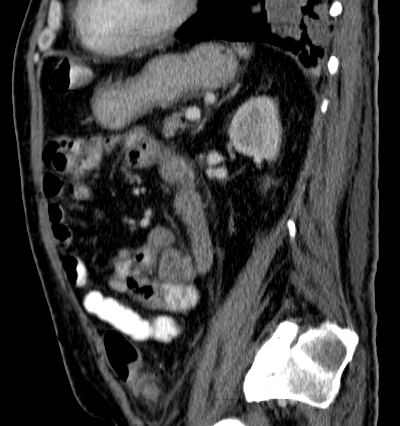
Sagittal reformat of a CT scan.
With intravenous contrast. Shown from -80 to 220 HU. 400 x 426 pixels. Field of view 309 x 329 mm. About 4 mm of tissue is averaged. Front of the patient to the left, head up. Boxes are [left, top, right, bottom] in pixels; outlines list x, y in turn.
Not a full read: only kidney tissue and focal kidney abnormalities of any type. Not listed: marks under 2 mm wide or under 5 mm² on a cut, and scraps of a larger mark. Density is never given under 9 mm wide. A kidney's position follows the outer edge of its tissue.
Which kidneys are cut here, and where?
Left kidney [226, 93, 283, 164].
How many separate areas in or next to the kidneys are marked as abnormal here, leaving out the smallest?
None.
The left kidney shows no marked focal lesion here.